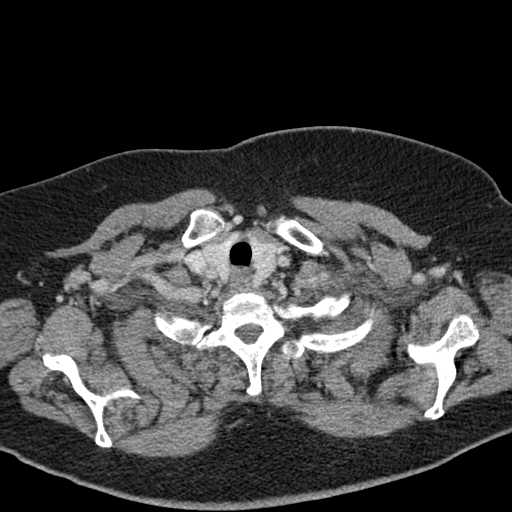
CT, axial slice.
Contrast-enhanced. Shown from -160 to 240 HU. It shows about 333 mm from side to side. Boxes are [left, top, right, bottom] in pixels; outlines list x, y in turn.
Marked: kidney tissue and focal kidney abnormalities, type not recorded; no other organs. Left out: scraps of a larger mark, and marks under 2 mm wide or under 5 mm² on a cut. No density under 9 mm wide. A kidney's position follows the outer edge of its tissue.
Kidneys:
This slice is about 24 cm above the level of the kidneys and shows no kidney.